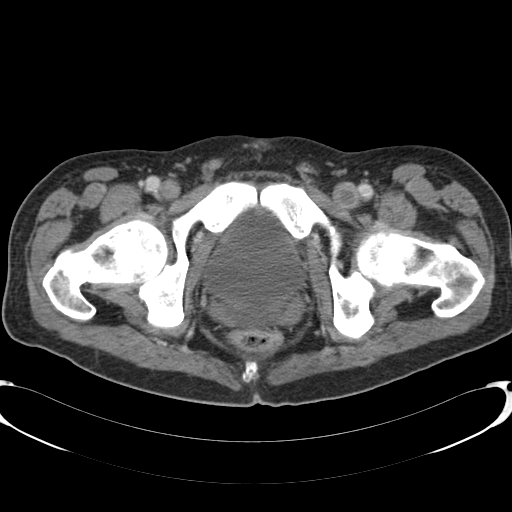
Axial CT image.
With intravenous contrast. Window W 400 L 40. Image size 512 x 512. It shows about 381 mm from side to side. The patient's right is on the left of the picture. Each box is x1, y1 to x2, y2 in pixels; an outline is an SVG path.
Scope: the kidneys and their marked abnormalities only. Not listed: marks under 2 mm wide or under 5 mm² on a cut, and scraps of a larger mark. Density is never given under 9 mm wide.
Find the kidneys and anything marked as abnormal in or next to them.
The slice lies below the level of the kidneys, by about 21 cm; no kidney tissue is cut.